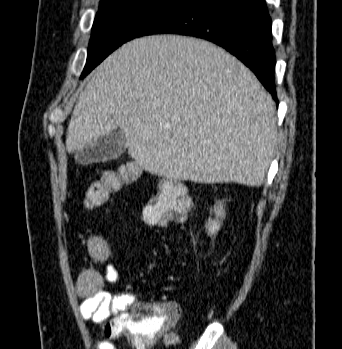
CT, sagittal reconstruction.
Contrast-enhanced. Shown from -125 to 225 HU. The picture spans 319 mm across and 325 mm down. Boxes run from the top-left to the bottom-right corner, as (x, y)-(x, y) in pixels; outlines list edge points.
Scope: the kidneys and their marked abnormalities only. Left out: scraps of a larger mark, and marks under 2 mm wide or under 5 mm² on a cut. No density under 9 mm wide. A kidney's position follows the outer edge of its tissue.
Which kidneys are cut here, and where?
The right renal parenchyma is at (207, 202)-(226, 233).
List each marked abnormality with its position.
No focal lesion is recorded in the right kidney on this cut.